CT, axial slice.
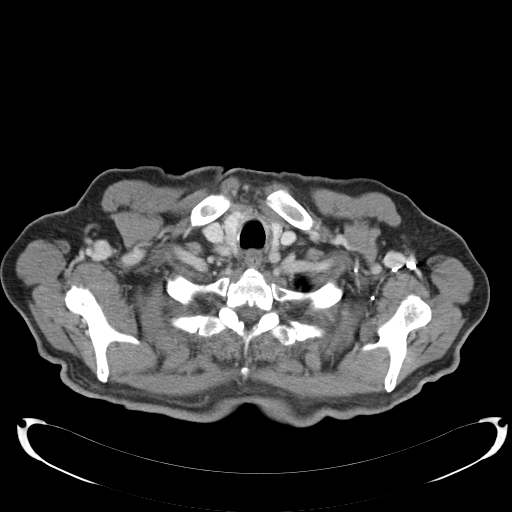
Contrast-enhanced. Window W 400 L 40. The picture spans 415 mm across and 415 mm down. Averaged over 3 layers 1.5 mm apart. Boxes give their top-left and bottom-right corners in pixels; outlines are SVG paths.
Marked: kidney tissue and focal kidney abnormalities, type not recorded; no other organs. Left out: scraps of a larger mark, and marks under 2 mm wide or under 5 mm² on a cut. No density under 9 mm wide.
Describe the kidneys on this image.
The slice lies above the level of the kidneys, by about 30 cm; no kidney tissue is cut.